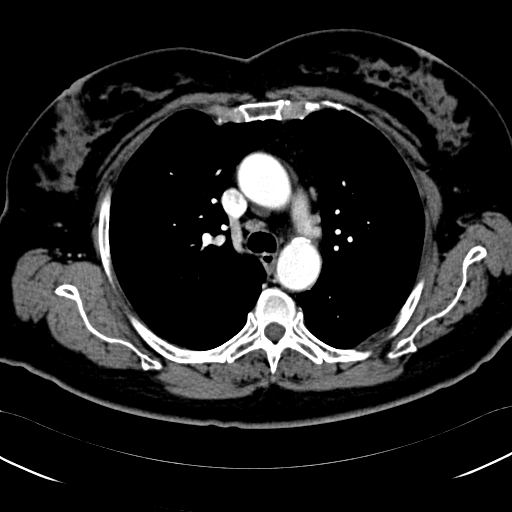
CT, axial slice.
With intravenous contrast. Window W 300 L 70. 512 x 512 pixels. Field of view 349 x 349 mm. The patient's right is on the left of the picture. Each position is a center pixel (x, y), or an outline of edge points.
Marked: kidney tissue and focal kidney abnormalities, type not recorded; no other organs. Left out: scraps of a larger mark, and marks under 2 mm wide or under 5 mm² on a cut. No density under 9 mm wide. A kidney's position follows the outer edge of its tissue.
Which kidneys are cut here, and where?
This slice is roughly 14 cm above the level of the kidneys and shows no kidney.
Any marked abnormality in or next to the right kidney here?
No.
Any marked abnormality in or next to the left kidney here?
No.